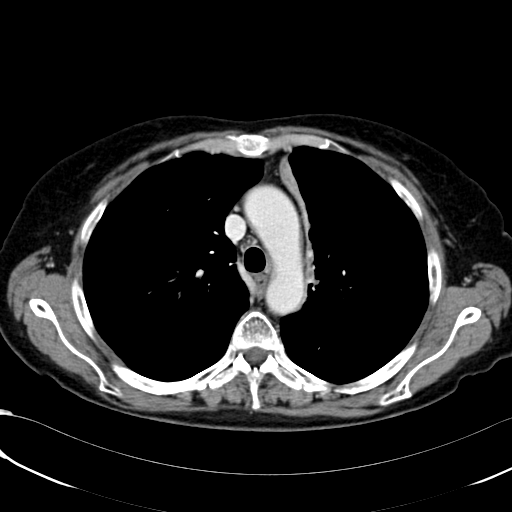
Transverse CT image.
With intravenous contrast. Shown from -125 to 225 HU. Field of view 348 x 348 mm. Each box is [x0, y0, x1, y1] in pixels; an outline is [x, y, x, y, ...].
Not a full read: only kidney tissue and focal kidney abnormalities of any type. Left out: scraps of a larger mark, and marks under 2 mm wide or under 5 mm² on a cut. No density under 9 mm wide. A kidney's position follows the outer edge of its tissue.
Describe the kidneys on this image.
No kidney is on this slice, which lies roughly 19 cm above the level of the kidneys.